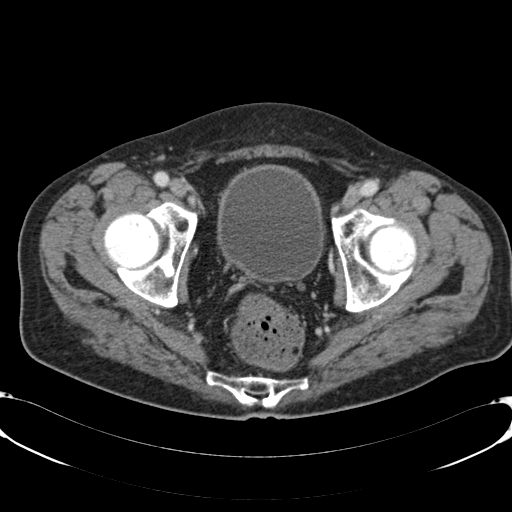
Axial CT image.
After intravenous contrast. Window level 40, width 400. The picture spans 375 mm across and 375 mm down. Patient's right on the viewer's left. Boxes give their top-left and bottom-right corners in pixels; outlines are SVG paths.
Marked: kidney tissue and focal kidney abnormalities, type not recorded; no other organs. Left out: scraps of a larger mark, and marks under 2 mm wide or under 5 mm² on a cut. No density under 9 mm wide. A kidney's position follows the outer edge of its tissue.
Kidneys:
No kidney is on this slice, which lies roughly 16 cm below the level of the kidneys.